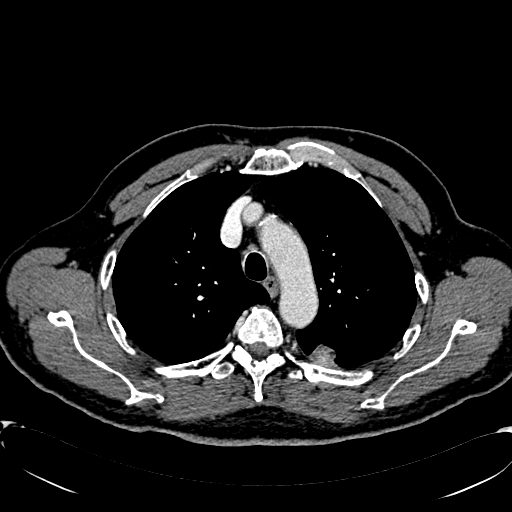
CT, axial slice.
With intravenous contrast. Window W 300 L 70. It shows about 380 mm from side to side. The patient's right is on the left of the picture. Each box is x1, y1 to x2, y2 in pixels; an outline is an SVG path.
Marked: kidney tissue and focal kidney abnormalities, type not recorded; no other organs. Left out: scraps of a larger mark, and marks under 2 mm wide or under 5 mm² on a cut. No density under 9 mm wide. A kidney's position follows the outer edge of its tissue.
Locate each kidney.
This slice is roughly 20 cm above the level of the kidney and shows no kidney.
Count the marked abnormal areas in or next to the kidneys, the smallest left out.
None.